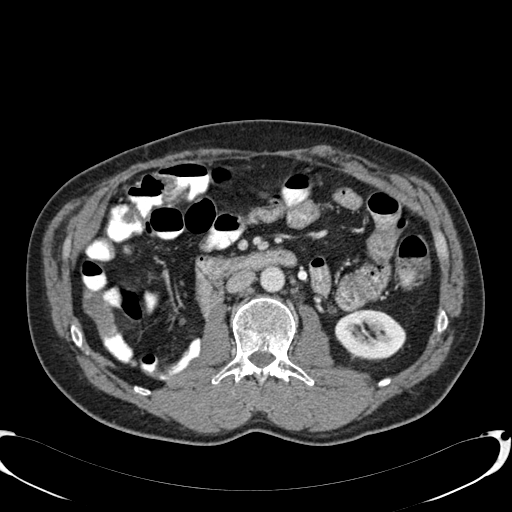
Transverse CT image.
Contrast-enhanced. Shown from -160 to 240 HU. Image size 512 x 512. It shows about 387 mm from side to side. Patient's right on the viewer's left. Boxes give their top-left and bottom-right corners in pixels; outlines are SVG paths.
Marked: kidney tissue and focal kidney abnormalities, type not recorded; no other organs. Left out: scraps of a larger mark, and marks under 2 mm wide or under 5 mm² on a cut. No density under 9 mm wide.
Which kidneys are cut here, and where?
No right kidney on this image. Left kidney tissue: x1=334 y1=309 x2=407 y2=361, cut through its lower pole.
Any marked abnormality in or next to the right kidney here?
No.
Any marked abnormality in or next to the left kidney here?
None to list on this cut.